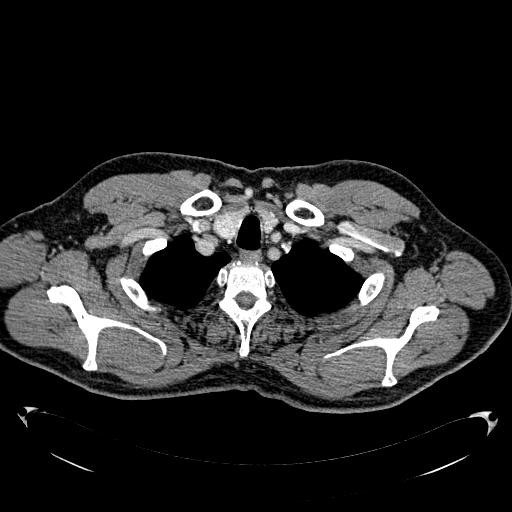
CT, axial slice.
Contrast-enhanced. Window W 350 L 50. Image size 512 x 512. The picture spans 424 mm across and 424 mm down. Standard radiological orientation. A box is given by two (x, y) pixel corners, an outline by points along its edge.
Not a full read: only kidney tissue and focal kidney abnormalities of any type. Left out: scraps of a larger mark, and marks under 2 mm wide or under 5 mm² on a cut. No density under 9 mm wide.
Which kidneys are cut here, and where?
This slice is roughly 26 cm above the level of the kidney and shows no kidney.
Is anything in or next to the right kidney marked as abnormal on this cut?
No.
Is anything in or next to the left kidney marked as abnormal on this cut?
No.